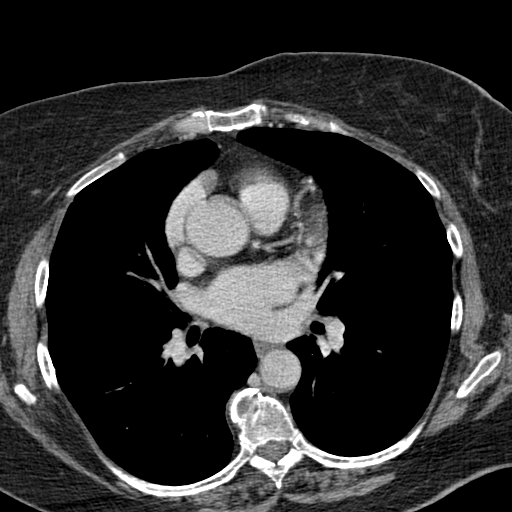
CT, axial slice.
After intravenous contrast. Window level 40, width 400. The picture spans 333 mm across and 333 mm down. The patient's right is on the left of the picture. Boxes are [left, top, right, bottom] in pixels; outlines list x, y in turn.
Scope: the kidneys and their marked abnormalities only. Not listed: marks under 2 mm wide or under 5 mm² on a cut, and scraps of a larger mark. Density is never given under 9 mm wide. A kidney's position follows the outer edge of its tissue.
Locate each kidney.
No kidney is on this slice, which lies roughly 12 cm above the level of the kidneys.
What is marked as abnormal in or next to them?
None.